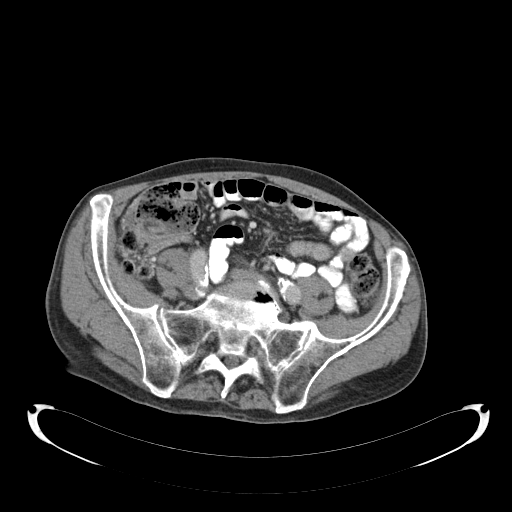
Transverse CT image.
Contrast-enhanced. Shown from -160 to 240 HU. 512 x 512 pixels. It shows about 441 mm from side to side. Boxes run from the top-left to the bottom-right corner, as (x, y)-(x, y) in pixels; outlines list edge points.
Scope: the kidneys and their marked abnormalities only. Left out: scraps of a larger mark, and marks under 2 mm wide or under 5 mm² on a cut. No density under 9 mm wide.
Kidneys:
This slice is roughly 3 cm below the level of the kidneys and shows no kidney.